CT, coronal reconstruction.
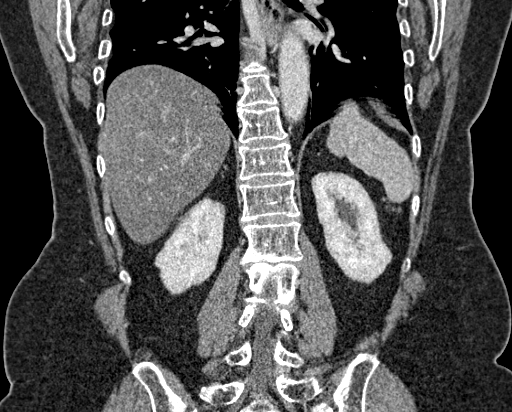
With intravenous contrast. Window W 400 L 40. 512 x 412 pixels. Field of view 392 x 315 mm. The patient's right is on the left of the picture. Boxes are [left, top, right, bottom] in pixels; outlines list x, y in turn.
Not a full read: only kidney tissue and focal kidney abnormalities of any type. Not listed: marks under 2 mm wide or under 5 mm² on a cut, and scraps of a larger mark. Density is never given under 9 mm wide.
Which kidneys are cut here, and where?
The right renal parenchyma is at [154, 196, 227, 295]. Left kidney [310, 171, 393, 284].
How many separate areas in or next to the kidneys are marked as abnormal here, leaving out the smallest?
None.
No focal lesion is recorded in either kidney on this cut.